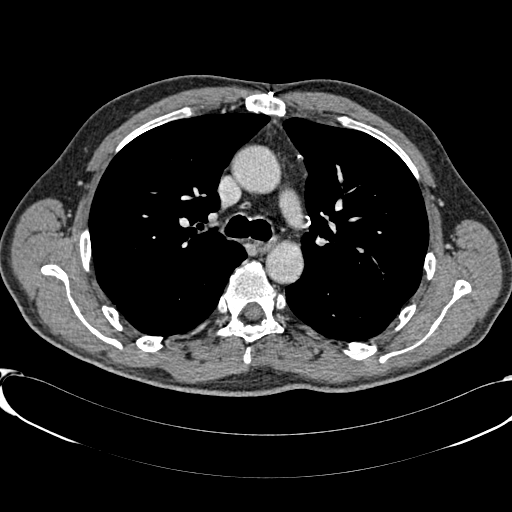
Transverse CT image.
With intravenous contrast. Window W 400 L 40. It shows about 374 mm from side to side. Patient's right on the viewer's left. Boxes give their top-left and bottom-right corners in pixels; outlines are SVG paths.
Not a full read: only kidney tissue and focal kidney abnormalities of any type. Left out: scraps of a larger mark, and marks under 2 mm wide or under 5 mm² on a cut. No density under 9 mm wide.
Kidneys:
This slice is about 16 cm above the level of the kidneys and shows no kidney.